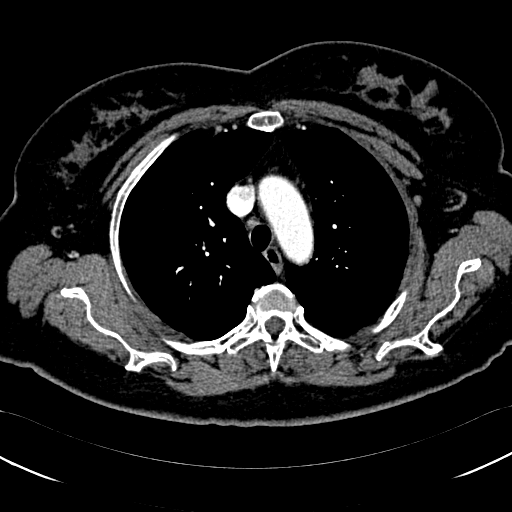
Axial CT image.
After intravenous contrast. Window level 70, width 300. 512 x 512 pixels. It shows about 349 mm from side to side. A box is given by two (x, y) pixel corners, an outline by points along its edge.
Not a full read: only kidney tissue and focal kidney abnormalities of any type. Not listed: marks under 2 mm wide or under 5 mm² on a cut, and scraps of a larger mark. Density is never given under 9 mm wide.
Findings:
The slice lies above the level of the kidneys, by about 16 cm; no kidney tissue is cut.